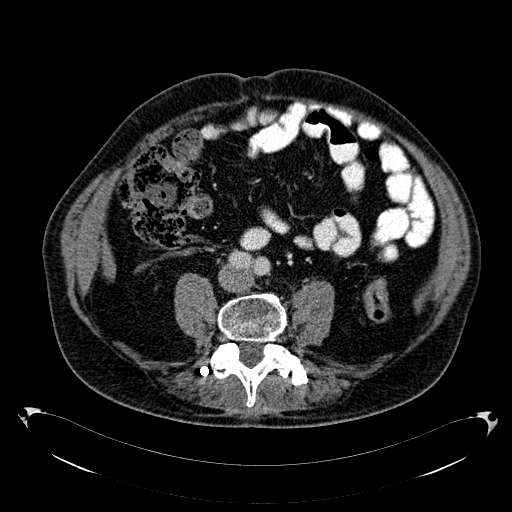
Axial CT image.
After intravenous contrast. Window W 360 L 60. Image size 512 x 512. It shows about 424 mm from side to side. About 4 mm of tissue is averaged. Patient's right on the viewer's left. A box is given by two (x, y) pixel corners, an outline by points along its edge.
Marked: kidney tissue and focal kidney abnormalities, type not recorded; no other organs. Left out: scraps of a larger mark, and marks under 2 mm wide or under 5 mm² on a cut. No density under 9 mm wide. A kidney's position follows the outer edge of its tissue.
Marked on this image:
The slice lies below the level of the kidney, by roughly 3 cm; no kidney tissue is cut.